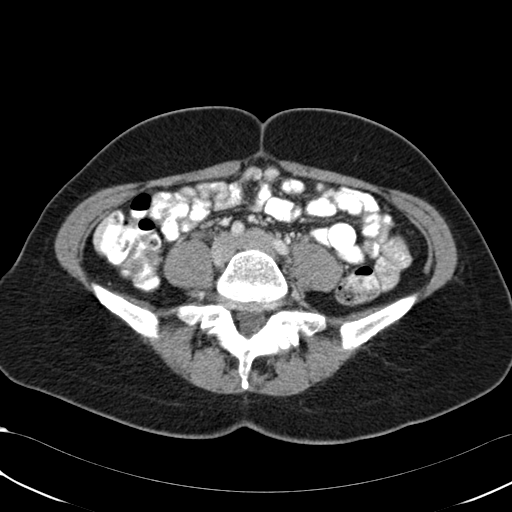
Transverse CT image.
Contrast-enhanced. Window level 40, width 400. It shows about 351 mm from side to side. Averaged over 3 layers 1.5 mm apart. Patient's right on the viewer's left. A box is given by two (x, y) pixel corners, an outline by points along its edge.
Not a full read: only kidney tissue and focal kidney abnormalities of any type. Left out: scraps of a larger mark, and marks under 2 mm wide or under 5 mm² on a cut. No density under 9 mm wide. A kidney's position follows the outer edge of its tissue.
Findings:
The slice lies below the level of the kidneys, by about 4 cm; no kidney tissue is cut.